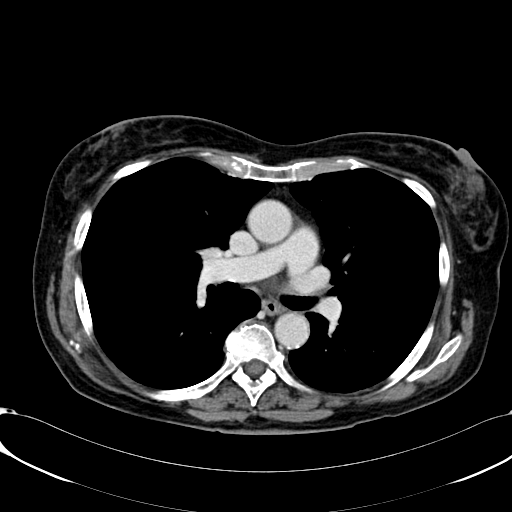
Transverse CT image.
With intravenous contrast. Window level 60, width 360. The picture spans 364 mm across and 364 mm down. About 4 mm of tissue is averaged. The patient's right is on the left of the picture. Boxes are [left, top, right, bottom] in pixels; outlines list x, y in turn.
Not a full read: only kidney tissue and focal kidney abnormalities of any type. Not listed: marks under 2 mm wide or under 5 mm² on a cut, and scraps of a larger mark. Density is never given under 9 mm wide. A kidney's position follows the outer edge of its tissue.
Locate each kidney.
This slice is roughly 17 cm above the level of the kidneys and shows no kidney.
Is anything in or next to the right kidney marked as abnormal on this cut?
No.
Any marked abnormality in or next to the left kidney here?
No.